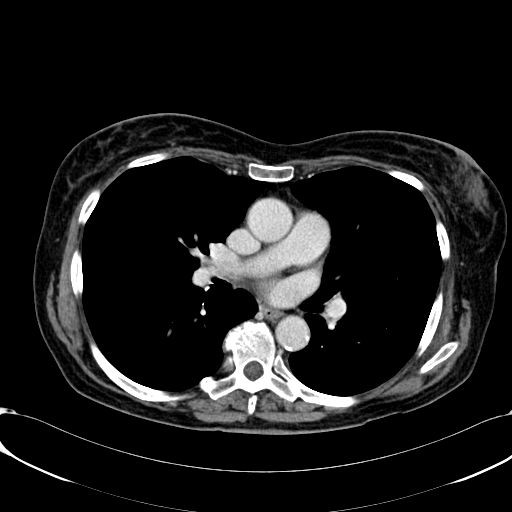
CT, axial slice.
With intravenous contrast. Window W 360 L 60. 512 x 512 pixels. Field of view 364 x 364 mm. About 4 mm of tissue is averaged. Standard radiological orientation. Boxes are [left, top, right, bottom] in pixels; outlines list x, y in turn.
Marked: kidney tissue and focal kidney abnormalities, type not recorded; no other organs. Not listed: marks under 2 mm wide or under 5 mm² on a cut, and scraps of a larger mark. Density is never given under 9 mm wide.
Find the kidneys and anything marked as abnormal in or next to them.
No kidney is on this slice, which lies roughly 16 cm above the level of the kidneys.